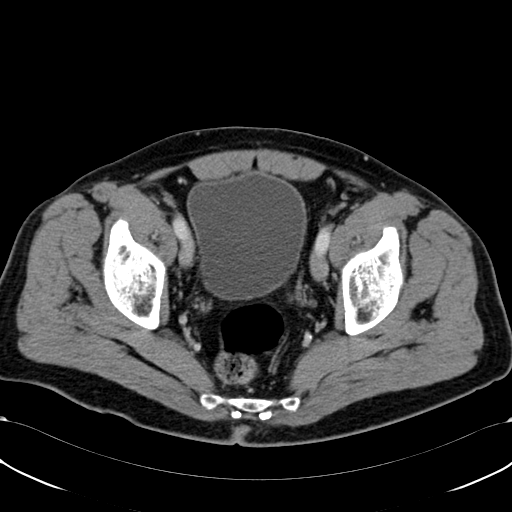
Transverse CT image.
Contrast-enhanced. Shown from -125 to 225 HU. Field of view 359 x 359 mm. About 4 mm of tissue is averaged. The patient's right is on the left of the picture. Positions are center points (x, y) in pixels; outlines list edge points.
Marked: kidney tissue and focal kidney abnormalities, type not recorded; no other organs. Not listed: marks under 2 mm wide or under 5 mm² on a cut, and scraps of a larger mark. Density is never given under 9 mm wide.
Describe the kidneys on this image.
This slice is about 12 cm below the level of the kidneys and shows no kidney.